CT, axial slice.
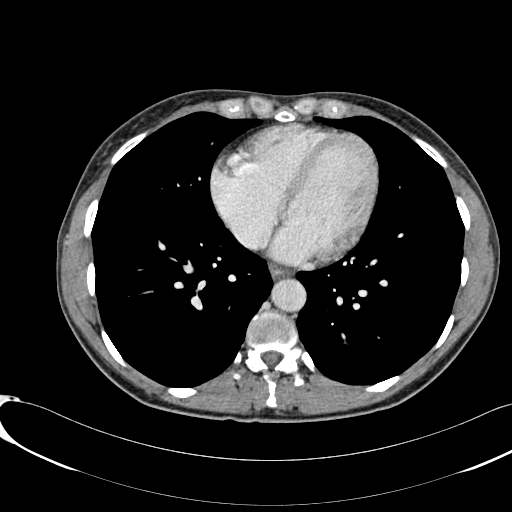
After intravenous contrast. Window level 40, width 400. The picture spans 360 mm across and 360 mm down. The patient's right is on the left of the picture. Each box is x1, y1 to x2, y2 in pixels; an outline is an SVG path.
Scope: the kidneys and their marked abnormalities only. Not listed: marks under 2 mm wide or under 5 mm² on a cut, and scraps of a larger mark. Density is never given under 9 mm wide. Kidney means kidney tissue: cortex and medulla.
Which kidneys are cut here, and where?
This slice is about 6 cm above the level of the kidneys and shows no kidney.
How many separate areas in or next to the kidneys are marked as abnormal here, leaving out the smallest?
None.